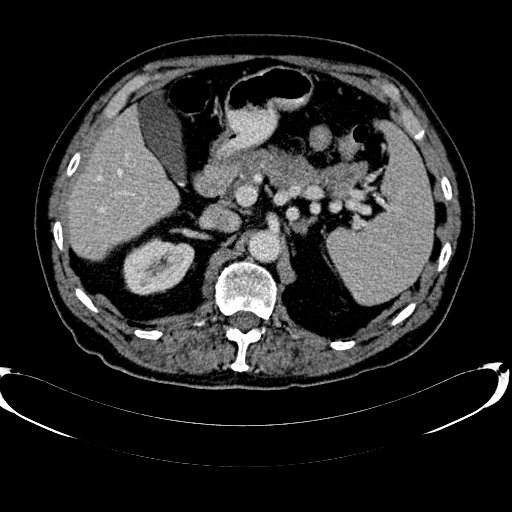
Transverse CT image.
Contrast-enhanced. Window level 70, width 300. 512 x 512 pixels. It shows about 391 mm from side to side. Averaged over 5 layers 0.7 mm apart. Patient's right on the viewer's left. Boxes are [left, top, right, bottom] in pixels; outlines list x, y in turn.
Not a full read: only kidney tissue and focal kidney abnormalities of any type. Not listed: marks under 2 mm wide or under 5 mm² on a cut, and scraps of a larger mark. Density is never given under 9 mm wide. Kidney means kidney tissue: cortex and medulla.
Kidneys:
Right kidney [122, 236, 196, 297], at the level of its upper third. The left kidney is not seen on this cut.
No abnormality is recorded in the right kidney on this cut.